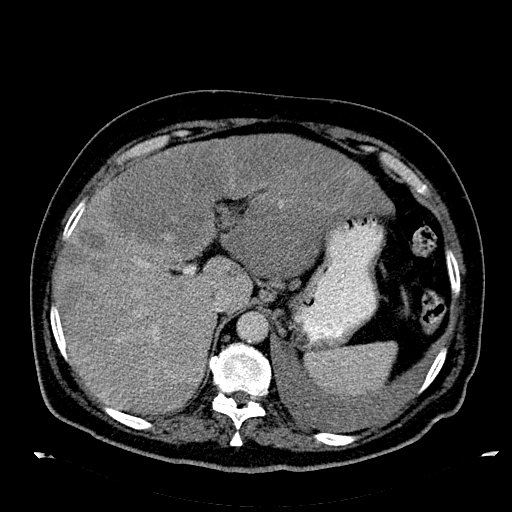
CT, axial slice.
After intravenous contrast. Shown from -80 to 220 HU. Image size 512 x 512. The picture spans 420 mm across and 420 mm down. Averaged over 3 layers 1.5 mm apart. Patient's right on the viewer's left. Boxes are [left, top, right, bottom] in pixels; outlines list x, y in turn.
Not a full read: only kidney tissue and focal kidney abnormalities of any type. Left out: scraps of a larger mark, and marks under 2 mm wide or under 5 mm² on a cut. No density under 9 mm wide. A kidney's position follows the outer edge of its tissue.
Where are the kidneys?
No kidney is on this slice, which lies roughly 3 cm above the level of the kidneys.
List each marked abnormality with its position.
None.